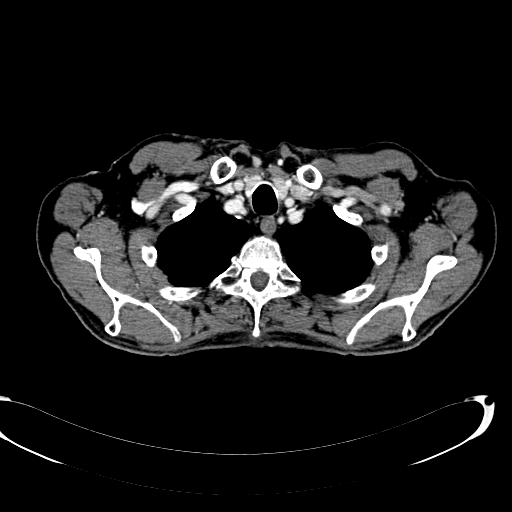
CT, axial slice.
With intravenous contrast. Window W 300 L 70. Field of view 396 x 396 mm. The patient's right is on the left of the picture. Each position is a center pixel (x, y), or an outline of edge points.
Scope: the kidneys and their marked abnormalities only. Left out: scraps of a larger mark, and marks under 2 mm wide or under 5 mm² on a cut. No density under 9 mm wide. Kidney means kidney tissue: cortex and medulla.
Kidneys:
The slice lies above the level of the kidney, by about 24 cm; no kidney tissue is cut.